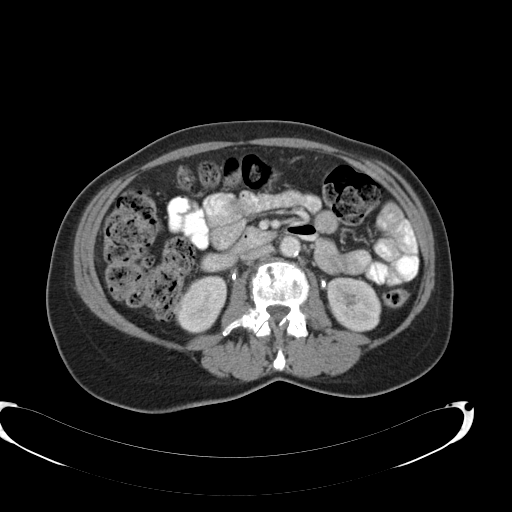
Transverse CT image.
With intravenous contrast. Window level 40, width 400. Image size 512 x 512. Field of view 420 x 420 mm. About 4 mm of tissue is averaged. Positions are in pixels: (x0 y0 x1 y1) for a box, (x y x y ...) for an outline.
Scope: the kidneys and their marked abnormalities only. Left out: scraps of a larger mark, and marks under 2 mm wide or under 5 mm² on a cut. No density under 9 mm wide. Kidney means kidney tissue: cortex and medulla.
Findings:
Right kidney tissue: (176 274 229 335); the slice crosses its lower third. Left kidney tissue: (325 276 384 334), cut through its lower third.
No focal abnormality is marked in either kidney on this image.